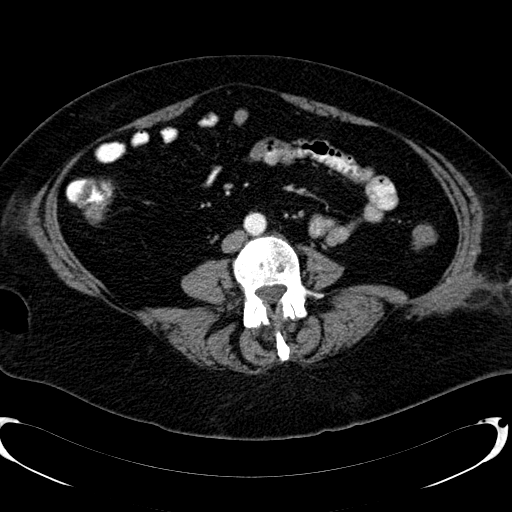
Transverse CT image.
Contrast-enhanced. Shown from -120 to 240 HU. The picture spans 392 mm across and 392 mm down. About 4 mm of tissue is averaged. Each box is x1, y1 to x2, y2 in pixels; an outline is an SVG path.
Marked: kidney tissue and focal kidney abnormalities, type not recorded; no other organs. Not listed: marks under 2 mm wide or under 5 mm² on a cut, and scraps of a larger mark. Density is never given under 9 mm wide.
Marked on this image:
No kidney is on this slice, which lies less than 3 cm below the level of the kidneys.